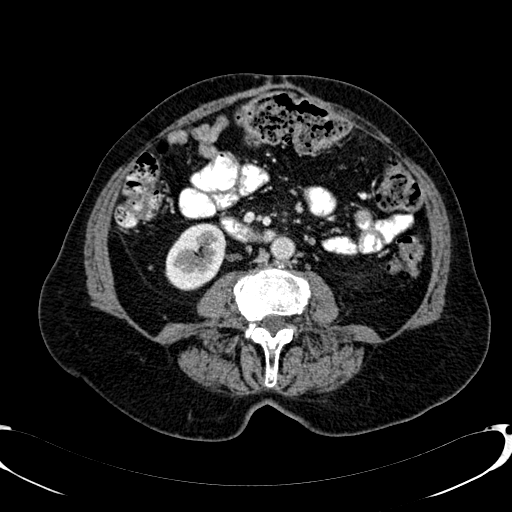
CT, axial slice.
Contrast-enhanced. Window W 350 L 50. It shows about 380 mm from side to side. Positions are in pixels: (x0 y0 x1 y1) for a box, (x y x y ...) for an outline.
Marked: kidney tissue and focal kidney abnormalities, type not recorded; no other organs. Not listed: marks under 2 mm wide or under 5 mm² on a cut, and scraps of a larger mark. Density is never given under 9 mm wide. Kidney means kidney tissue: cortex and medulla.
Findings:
The right renal parenchyma is at (165 222 226 291); the slice crosses its lower third. This cut lies at the very end of the left kidney.
The right kidney shows no marked abnormality here.